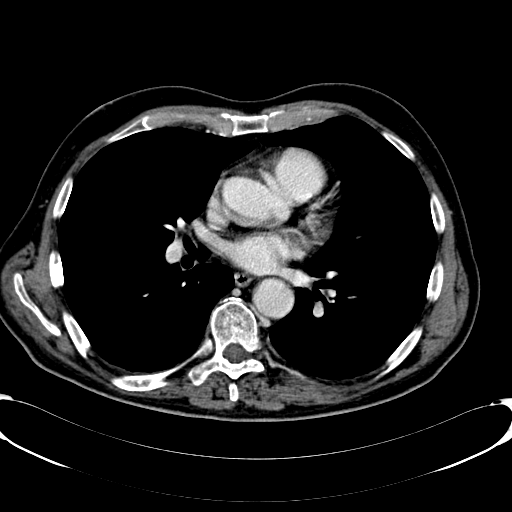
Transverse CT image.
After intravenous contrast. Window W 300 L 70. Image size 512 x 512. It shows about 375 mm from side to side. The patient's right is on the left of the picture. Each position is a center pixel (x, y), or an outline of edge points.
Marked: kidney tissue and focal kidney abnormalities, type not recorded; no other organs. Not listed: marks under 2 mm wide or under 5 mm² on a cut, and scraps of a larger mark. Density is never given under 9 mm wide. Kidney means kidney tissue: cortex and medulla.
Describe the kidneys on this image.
No kidney is on this slice, which lies about 12 cm above the level of the kidneys.